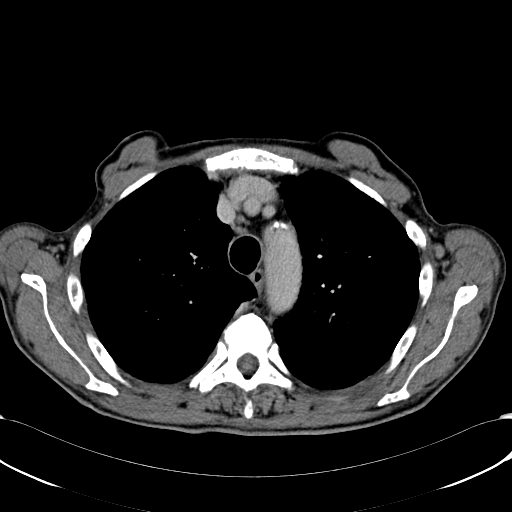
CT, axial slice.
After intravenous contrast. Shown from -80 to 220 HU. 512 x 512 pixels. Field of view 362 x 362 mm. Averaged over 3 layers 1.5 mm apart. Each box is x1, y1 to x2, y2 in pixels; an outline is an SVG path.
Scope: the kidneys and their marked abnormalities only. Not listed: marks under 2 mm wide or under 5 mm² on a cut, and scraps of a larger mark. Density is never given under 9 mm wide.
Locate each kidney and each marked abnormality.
This slice is roughly 22 cm above the level of the kidneys and shows no kidney.